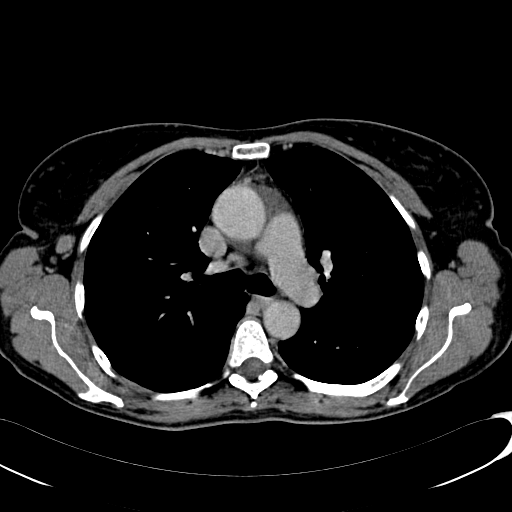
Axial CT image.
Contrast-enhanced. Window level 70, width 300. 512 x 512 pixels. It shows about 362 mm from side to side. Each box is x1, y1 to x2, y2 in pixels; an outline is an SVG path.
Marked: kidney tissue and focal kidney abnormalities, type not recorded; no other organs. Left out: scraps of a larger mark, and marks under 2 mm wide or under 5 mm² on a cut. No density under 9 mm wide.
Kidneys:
This slice is about 13 cm above the level of the kidneys and shows no kidney.